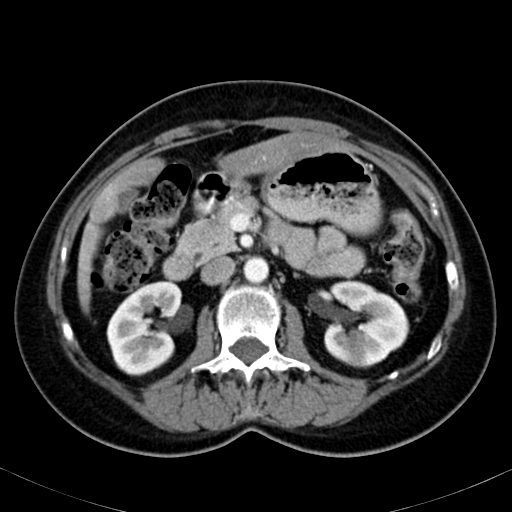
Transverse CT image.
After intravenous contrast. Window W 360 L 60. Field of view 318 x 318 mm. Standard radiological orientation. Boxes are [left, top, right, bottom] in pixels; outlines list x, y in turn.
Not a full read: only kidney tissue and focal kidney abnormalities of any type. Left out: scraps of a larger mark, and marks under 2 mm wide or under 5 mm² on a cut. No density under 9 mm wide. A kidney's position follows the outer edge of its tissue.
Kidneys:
Right kidney tissue: outline [156, 282, 174, 283, 182, 293, 181, 303, 176, 313, 172, 317, 163, 316, 164, 313, 162, 310, 164, 309, 162, 308, 154, 308, 150, 313, 145, 313, 143, 315, 143, 321, 147, 331, 149, 332, 148, 334, 150, 337, 152, 337, 160, 332, 168, 333, 173, 341, 174, 352, 172, 356, 161, 366, 144, 374, 131, 375, 126, 373, 117, 366, 112, 355, 111, 347, 108, 342, 107, 327, 111, 317, 120, 305, 130, 295, 135, 293, 142, 287], at the level of its interpolar region. Left kidney tissue: outline [352, 281, 366, 283, 371, 285, 377, 291, 380, 291, 392, 297, 401, 305, 407, 317, 409, 330, 405, 342, 392, 351, 381, 362, 366, 365, 366, 361, 361, 354, 356, 354, 351, 351, 348, 351, 345, 355, 347, 363, 343, 363, 333, 356, 326, 347, 325, 336, 326, 329, 328, 326, 342, 325, 344, 330, 348, 332, 356, 331, 362, 324, 368, 322, 367, 313, 365, 314, 361, 311, 352, 310, 346, 304, 341, 303, 332, 293, 332, 286, 335, 283], at the level of its interpolar region.
The left kidney has a lesion of 1.5 x 0.9 cm, posterior part, at [344, 350, 367, 368]; mean about 95 HU, close to the kidney tissue beside it (about 110 HU).
The right kidney shows no marked lesion here.